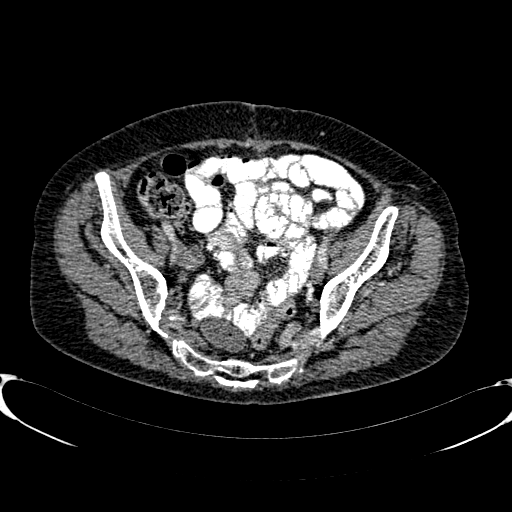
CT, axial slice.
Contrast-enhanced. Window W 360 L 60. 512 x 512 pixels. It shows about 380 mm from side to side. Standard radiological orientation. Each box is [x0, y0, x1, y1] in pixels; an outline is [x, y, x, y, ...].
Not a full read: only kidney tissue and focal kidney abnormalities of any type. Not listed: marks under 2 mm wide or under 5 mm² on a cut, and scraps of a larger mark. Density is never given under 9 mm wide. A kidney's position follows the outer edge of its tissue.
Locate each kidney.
The slice lies below the level of the kidney, by roughly 7 cm; no kidney tissue is cut.
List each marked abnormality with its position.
None.